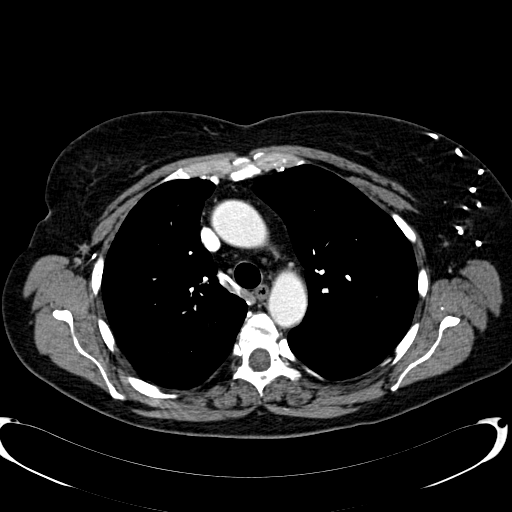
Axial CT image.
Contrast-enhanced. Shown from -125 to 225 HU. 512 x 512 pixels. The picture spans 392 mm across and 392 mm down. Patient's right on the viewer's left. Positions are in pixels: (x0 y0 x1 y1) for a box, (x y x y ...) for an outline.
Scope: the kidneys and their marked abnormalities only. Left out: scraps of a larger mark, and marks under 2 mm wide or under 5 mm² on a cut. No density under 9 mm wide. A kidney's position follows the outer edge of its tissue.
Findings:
No kidney is on this slice, which lies roughly 21 cm above the level of the kidneys.